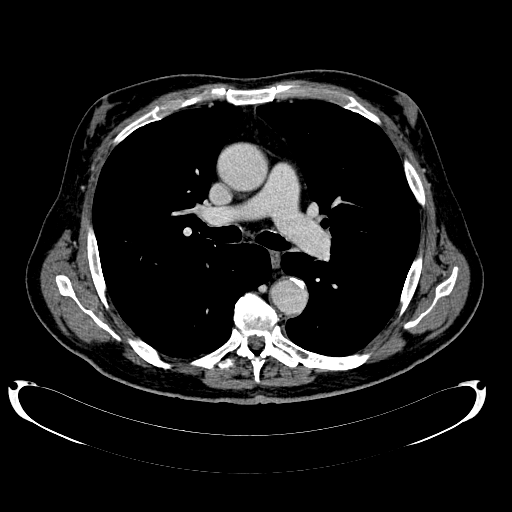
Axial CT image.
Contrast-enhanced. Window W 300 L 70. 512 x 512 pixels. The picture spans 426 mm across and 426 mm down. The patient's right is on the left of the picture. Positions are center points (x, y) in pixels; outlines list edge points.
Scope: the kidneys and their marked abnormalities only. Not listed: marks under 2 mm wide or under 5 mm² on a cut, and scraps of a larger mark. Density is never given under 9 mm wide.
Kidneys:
No kidney is on this slice, which lies about 15 cm above the level of the kidneys.